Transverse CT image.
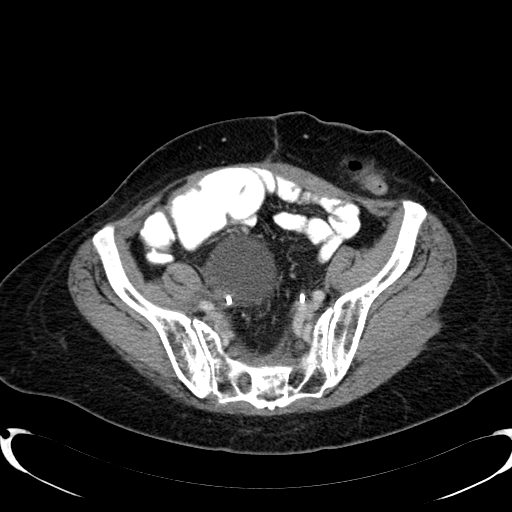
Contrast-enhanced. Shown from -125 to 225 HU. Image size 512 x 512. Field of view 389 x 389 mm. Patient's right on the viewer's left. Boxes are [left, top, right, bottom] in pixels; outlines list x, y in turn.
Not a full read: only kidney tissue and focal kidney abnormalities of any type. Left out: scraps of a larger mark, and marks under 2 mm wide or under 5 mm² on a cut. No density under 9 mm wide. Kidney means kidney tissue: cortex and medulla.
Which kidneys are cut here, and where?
The slice lies below the level of the kidneys, by about 10 cm; no kidney tissue is cut.
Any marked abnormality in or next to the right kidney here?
No.
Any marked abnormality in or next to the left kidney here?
No.